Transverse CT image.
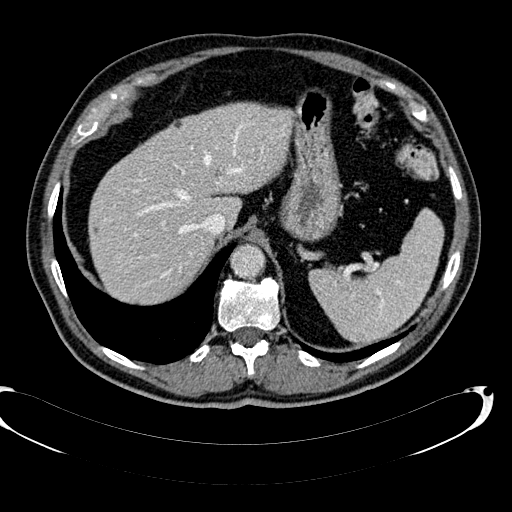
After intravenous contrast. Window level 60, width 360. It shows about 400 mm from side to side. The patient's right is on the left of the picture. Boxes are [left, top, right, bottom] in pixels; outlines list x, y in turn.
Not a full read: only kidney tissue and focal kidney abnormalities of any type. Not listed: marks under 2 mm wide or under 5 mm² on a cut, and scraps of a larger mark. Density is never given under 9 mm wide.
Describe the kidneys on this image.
No kidney is on this slice, which lies about 4 cm above the level of the kidney.